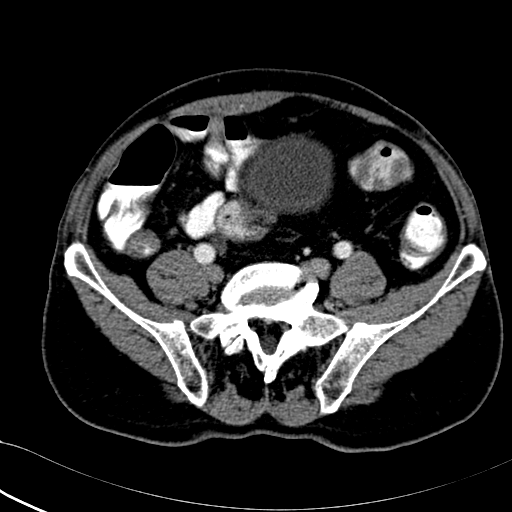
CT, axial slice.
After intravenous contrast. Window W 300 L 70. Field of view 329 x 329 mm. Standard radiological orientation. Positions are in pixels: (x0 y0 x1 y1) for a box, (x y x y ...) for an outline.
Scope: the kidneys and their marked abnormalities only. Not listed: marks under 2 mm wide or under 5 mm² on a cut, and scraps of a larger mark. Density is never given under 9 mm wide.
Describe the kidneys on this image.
This slice is about 7 cm below the level of the kidney and shows no kidney.